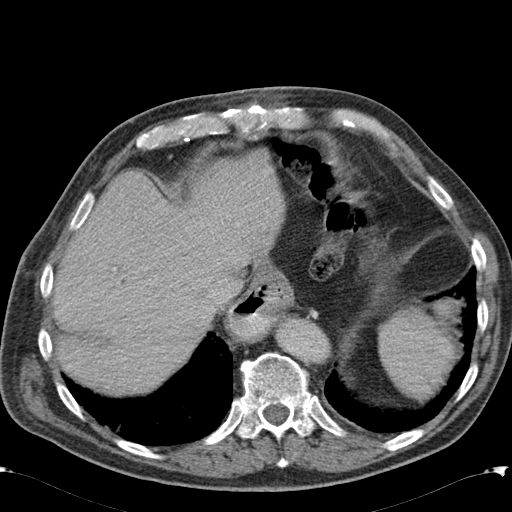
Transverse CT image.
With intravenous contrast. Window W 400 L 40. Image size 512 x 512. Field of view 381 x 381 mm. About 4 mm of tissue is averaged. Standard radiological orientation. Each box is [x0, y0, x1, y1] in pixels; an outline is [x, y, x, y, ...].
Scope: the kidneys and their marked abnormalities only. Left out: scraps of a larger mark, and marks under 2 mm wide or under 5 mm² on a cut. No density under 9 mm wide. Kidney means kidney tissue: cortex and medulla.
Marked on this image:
The slice lies above the level of the kidneys, by about 3 cm; no kidney tissue is cut.